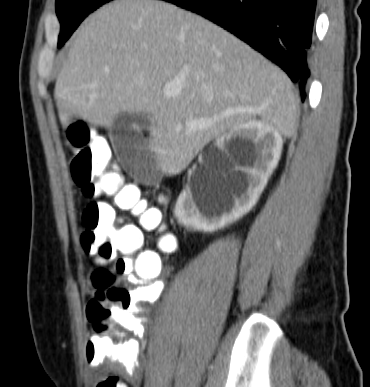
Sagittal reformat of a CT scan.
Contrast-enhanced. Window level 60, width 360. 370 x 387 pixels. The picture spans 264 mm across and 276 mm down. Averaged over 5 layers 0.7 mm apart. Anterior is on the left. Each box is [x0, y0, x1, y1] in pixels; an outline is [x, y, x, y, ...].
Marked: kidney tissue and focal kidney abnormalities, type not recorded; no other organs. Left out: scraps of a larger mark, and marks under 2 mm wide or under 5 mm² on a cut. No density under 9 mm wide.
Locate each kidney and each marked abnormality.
Right kidney [173, 117, 285, 234].
No focal abnormality is marked in the right kidney on this image.